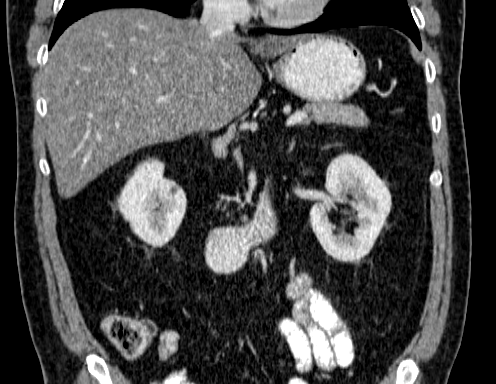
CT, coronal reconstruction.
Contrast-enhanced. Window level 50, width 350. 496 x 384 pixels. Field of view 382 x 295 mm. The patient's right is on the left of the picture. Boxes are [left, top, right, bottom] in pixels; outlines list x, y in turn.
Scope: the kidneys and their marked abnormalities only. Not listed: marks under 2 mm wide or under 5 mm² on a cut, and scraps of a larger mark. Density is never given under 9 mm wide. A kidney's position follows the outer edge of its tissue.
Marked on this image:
Right kidney tissue: outline [146, 160, 158, 160, 162, 162, 164, 166, 164, 176, 177, 183, 176, 187, 170, 189, 169, 193, 171, 195, 175, 196, 177, 192, 181, 189, 184, 189, 186, 195, 185, 212, 176, 231, 176, 234, 163, 246, 151, 246, 137, 236, 131, 230, 128, 223, 123, 218, 119, 207, 122, 189, 125, 183, 131, 176, 131, 174, 136, 170, 135, 166]. Left kidney tissue: [309, 152, 394, 263].
| Finding and side | Description | Size on this cut | Attenuation | Position |
|---|---|---|---|---|
| focal lesion, right kidney | medial part | 10 by 8 mm | - | [168, 184, 183, 198] |
No focal lesion is recorded in the left kidney on this cut.